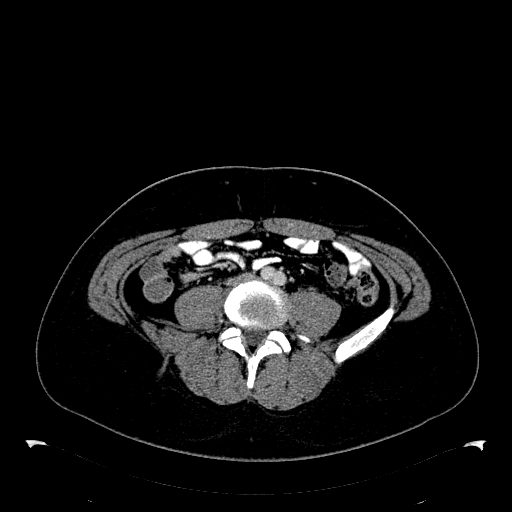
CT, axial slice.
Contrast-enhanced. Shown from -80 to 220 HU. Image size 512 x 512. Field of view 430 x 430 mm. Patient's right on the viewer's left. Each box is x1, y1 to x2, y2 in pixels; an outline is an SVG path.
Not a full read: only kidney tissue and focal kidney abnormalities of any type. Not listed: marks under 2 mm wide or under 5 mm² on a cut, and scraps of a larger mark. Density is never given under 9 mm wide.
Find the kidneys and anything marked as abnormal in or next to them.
The slice lies below the level of the kidneys, by roughly 5 cm; no kidney tissue is cut.